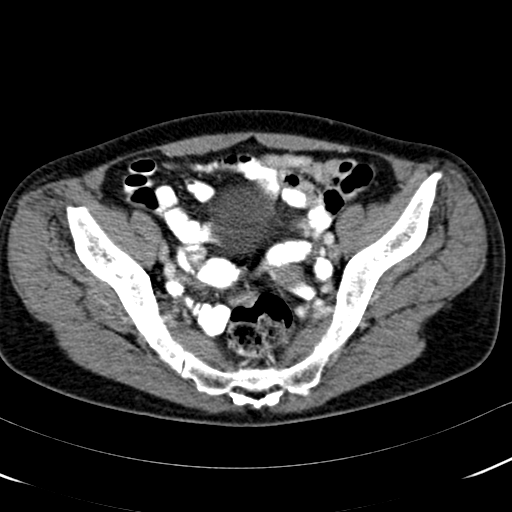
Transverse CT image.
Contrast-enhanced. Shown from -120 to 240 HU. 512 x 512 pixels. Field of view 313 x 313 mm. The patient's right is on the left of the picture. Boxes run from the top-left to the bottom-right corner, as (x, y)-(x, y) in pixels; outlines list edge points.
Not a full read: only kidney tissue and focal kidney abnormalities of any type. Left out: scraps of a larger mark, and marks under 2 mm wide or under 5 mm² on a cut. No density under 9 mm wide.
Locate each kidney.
The slice lies below the level of the kidneys, by about 12 cm; no kidney tissue is cut.
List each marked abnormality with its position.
None.